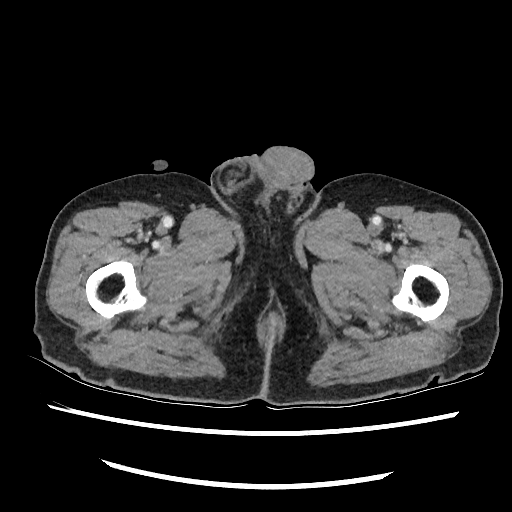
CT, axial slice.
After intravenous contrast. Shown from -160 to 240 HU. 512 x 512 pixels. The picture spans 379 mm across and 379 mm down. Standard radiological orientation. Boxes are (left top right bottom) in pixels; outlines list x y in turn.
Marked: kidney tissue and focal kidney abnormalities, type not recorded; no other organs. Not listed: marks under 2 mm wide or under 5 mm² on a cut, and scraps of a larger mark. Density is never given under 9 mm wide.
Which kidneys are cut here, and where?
This slice is roughly 26 cm below the level of the kidneys and shows no kidney.
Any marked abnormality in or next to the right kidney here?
No.
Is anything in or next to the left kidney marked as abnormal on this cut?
No.